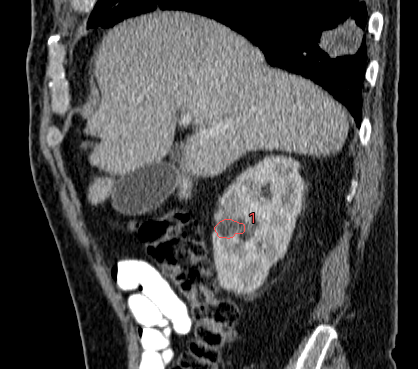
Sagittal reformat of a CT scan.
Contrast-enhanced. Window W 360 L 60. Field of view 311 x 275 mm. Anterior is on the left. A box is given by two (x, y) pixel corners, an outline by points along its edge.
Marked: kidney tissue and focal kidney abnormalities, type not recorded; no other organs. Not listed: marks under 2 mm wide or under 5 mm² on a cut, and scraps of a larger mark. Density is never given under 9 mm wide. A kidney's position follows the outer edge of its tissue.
Right kidney tissue: outline (268, 155) (288, 155) (290, 157) (294, 157) (300, 162) (300, 173) (302, 175) (304, 182) (304, 192) (306, 199) (301, 207) (300, 213) (296, 217) (295, 228) (292, 233) (291, 240) (285, 249) (284, 256) (275, 263) (268, 273) (266, 280) (260, 286) (260, 288) (255, 292) (242, 292) (240, 294) (236, 294) (226, 288) (222, 288) (219, 284) (217, 278) (217, 269) (215, 266) (215, 249) (212, 238) (215, 229) (221, 236) (231, 236) (234, 232) (241, 232) (243, 230) (243, 227) (233, 222) (223, 222) (216, 228) (214, 216) (218, 209) (218, 200) (223, 192) (240, 175) (242, 175) (260, 159).
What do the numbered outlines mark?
1. Lesion of the right kidney, anterior part, 20 by 12 mm, attenuation near 15 HU, hypodense to the adjacent parenchyma (80 HU).